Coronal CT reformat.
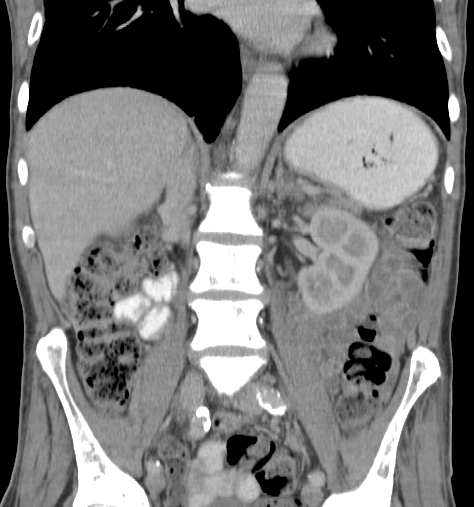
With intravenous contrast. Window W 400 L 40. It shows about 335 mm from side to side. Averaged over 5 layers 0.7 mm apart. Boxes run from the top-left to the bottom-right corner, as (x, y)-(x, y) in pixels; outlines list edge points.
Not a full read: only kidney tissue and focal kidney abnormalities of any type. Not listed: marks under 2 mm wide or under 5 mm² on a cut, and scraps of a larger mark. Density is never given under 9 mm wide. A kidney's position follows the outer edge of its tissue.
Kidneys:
The right renal parenchyma is at (107, 221)-(132, 237). Left kidney (294, 203)-(381, 317).
The right kidney shows no marked abnormality here.